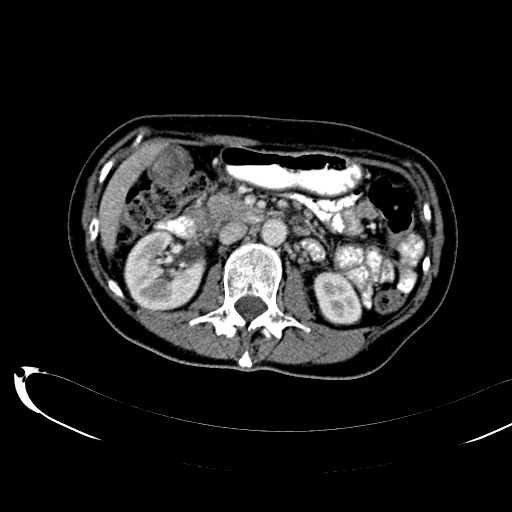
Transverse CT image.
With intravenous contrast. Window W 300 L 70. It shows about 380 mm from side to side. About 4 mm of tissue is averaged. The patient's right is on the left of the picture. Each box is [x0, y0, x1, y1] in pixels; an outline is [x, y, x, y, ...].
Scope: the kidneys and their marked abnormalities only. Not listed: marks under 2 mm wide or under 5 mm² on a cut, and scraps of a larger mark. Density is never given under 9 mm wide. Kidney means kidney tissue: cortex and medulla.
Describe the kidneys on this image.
Right kidney tissue: outline [155, 232, 166, 232, 169, 233, 169, 235, 171, 235, 170, 244, 164, 250, 162, 255, 158, 257, 159, 266, 166, 271, 164, 275, 168, 279, 170, 280, 172, 278, 172, 274, 174, 273, 174, 271, 180, 271, 181, 269, 185, 269, 199, 260, 205, 260, 206, 263, 205, 269, 203, 270, 201, 282, 199, 283, 199, 286, 193, 298, 185, 305, 180, 306, 177, 309, 151, 310, 140, 306, 133, 298, 131, 291, 129, 290, 127, 283, 125, 282, 125, 265, 127, 264, 129, 253, 141, 238], at the level of its middle third. Left kidney tissue: outline [323, 272, 335, 272, 336, 274, 344, 275, 344, 277, 350, 283, 350, 285, 353, 287, 354, 291, 358, 296, 358, 299, 360, 300, 362, 310, 361, 317, 357, 322, 350, 323, 349, 325, 342, 325, 341, 323, 330, 322, 322, 314, 321, 308, 319, 307, 317, 296, 315, 295, 314, 283, 315, 278, 319, 274, 322, 274], at the level of its lower third.
No lesion is recorded in either kidney on this cut.